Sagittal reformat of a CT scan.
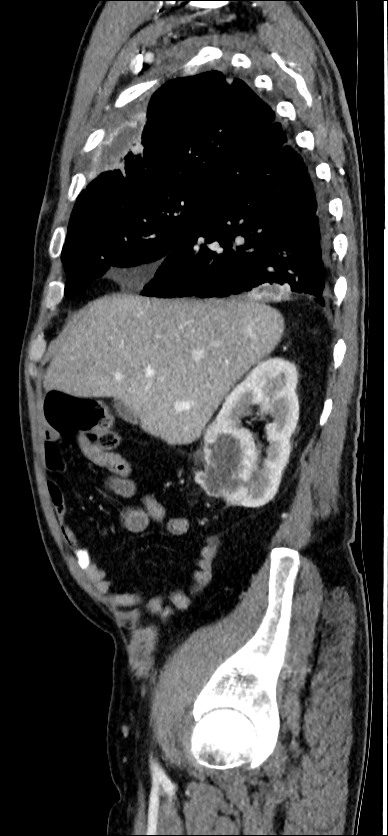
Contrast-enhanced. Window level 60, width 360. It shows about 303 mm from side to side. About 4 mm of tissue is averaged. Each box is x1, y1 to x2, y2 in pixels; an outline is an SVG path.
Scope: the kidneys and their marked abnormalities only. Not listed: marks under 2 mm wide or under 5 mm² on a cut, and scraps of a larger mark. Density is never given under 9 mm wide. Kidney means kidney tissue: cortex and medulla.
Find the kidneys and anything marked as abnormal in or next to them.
Right kidney tissue: outline M274 358L284 359L293 363L297 370L296 391L299 404L298 419L297 424L295 426V432L290 439V456L281 476L279 487L274 498L263 507L245 508L227 501L225 496L221 491L226 490L229 493L236 492L239 489L238 485L242 481L241 479L236 478L241 468L240 463L243 455L242 450L239 441L230 434L222 433L217 437L216 441L209 446L211 449L210 459L212 462V467L206 473L207 476L202 478L209 492L195 480V476L205 471L204 440L206 432L214 423L226 399L258 364L267 359Z.
[{"finding": "abnormality", "kidney": "right", "site": "anterior lower third", "size": "50 mm", "density": "about 25 HU inside, darker than the nearby kidney tissue (about 140 HU)", "location": "outline M221 433L231 434L240 442L243 456L240 464L241 469L235 477L242 479V482L239 485V490L237 492L228 493L224 490H221V495L211 496L205 482L201 477L205 476L207 474L206 472L209 469V467L212 466V463L210 461L211 450L209 445L212 444L216 440L217 436Z"}]